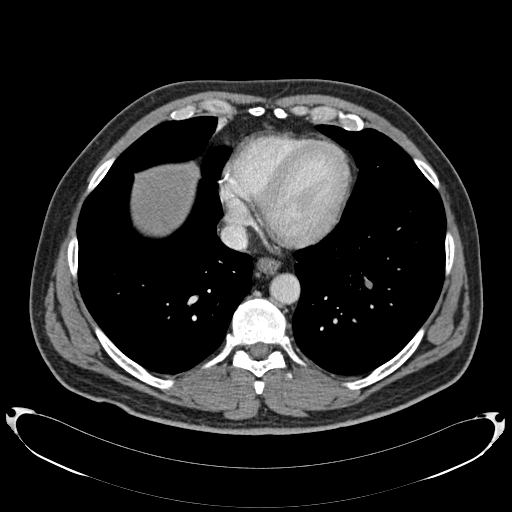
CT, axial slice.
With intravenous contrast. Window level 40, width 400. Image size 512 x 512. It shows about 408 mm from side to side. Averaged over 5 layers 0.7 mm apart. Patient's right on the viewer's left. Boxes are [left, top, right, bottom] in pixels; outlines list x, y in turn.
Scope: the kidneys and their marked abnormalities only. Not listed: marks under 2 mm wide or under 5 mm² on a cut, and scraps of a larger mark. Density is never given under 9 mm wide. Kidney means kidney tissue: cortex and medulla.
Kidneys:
No kidney is on this slice, which lies roughly 11 cm above the level of the kidneys.